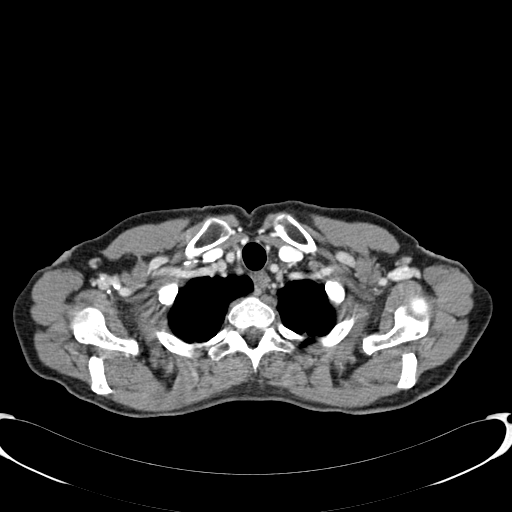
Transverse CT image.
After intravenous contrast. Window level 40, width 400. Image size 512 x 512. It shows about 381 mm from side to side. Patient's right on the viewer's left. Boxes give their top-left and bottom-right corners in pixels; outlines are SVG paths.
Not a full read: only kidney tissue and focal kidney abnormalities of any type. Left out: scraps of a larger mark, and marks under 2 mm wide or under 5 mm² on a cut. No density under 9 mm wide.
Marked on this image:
No kidney is on this slice, which lies about 26 cm above the level of the kidneys.